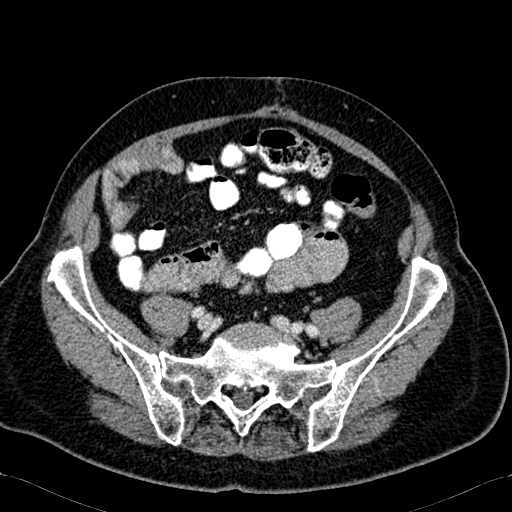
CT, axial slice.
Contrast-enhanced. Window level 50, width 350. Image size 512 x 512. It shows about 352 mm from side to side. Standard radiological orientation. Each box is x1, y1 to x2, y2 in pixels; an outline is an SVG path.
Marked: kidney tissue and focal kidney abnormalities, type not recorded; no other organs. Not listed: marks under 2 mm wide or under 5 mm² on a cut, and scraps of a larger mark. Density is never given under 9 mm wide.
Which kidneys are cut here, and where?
The slice lies below the level of the kidney, by roughly 6 cm; no kidney tissue is cut.
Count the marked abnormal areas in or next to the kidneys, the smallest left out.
None.